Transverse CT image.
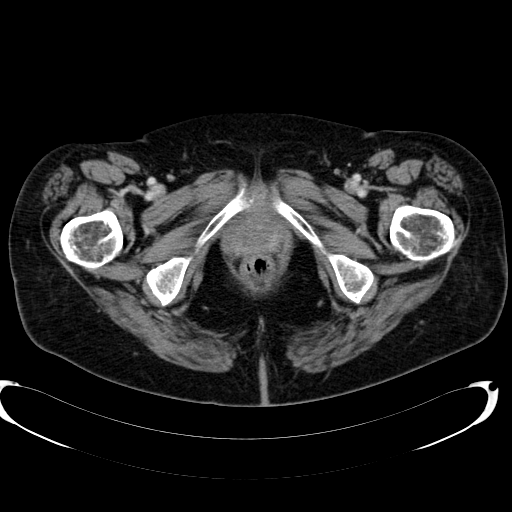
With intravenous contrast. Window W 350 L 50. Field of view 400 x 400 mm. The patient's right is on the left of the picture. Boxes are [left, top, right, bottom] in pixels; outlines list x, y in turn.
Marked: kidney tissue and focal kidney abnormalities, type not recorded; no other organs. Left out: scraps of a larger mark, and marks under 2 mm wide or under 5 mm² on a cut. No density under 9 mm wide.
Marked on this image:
No kidney is on this slice, which lies about 18 cm below the level of the kidneys.